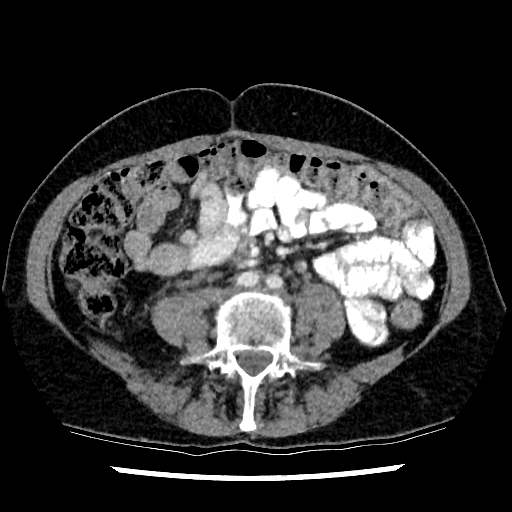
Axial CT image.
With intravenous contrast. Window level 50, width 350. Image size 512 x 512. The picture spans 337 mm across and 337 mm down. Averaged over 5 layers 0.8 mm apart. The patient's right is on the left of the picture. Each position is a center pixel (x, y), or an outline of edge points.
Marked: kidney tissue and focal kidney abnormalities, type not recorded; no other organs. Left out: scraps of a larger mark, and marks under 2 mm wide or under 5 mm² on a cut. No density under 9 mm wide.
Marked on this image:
The slice lies below the level of the kidneys, by less than 3 cm; no kidney tissue is cut.